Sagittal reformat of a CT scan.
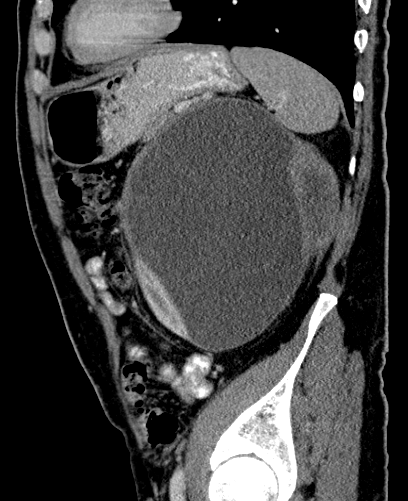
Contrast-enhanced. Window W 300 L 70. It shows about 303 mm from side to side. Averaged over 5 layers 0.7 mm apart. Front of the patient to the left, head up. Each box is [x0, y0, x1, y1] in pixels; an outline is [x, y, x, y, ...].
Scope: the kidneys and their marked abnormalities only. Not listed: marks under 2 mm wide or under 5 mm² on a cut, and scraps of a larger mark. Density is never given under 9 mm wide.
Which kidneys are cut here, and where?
Left kidney tissue: in two parts, outline [132, 254, 145, 267, 154, 273, 161, 283, 165, 293, 171, 301, 171, 304, 174, 306, 182, 320, 183, 326, 186, 330, 185, 333, 188, 338, 187, 341, 168, 328, 154, 311, 140, 285, 136, 267, 132, 259] and outline [288, 132, 311, 144, 331, 164, 333, 172, 337, 179, 340, 208, 338, 222, 335, 231, 328, 243, 308, 266, 308, 259, 304, 251, 303, 219, 296, 206, 292, 191, 292, 142].
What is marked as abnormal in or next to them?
- 190 x 142 mm lesion of the left kidney, outline [222, 97, 241, 99, 269, 110, 273, 114, 274, 121, 287, 131, 292, 141, 292, 189, 297, 207, 303, 218, 304, 250, 308, 258, 308, 263, 304, 276, 296, 292, 284, 309, 260, 332, 259, 335, 234, 348, 220, 352, 208, 352, 196, 347, 188, 341, 182, 321, 178, 316, 177, 312, 170, 304, 171, 302, 165, 294, 162, 286, 154, 274, 145, 268, 131, 251, 128, 242, 129, 231, 122, 220, 121, 202, 122, 192, 128, 174, 136, 158, 148, 144, 158, 127, 171, 117, 196, 104, 207, 100]; mean about 15 HU, close to water in density.